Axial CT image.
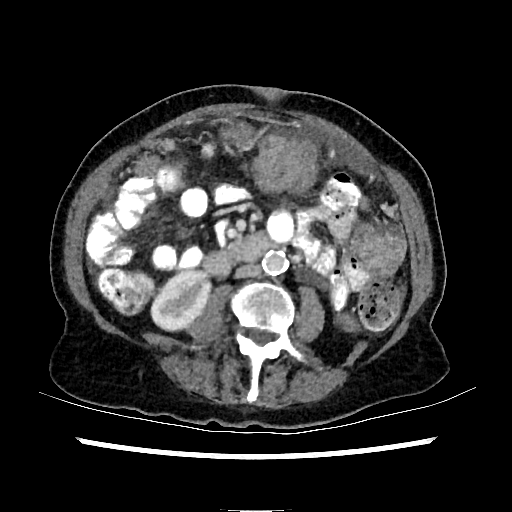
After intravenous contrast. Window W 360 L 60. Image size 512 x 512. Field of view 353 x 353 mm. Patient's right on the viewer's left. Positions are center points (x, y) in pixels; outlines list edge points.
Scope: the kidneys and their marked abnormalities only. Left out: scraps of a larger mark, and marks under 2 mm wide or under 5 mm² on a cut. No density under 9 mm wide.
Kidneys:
Right kidney tissue: outline (187, 272) (201, 272) (208, 276) (210, 289) (205, 305) (192, 320) (180, 329) (164, 329) (154, 322) (154, 300) (159, 292) (175, 277), at the level of its lower pole. The left kidney is not seen on this cut.
No focal abnormality is marked in the right kidney on this image.